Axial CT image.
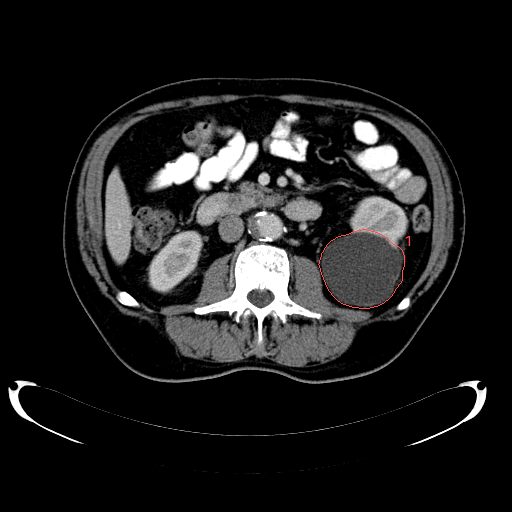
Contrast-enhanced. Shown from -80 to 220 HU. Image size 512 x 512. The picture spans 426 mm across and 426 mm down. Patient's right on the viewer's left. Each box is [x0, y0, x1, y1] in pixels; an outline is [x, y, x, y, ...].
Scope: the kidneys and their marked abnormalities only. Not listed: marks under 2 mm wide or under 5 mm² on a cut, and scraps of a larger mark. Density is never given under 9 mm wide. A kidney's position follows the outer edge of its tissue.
Right kidney tissue: [147, 229, 204, 294], at the level of its lower third. Left kidney tissue: outline [370, 197, 386, 199, 386, 201, 397, 206, 404, 213, 406, 218, 406, 228, 404, 233, 397, 241, 398, 247, 393, 246, 386, 239, 374, 233, 366, 231, 352, 233, 353, 218, 358, 207, 366, 200, 364, 198].
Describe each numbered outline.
1. The left kidney has an abnormality of 6.9 x 6.3 cm, about 5 HU inside, near water density.